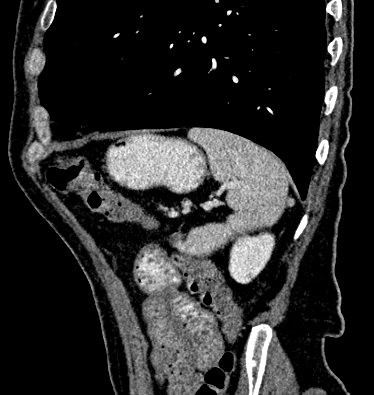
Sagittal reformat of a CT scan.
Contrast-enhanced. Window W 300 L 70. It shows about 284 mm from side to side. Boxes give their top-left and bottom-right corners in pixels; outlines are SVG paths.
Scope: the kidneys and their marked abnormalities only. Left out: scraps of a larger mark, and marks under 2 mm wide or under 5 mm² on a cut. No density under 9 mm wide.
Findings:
Left kidney tissue: outline M262 235H270L274 239V248L268 262L260 274L251 282L239 283L235 281L230 272L231 252L234 246V242L240 237H258Z.